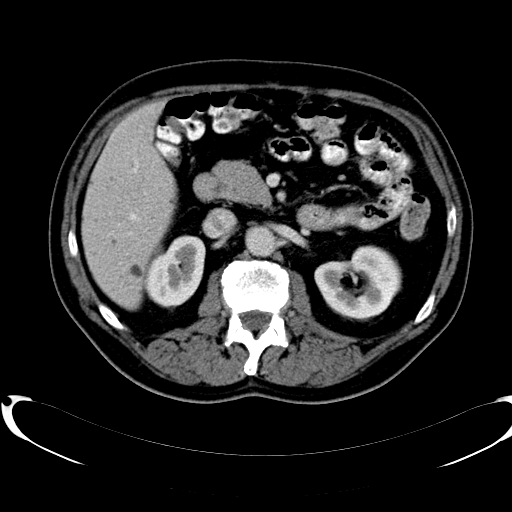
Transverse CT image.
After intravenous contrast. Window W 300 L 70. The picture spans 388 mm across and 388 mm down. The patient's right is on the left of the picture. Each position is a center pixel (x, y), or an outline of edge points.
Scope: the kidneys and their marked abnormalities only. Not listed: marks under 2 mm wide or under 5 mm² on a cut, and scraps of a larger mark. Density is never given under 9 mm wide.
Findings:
Right kidney tissue: outline (182, 236) (194, 236) (195, 238) (201, 240) (205, 244) (206, 256) (202, 280) (199, 283) (195, 292) (182, 304) (176, 306) (164, 306) (157, 304) (150, 297) (148, 283) (146, 282) (150, 265) (161, 252) (165, 252) (168, 250) (168, 248) (173, 243) (174, 240) (181, 238); the slice crosses its upper pole. Left kidney tissue: outline (362, 247) (375, 247) (383, 249) (392, 257) (397, 266) (399, 267) (400, 288) (395, 294) (395, 296) (392, 298) (391, 304) (383, 313) (367, 319) (356, 319) (339, 314) (337, 311) (335, 311) (332, 307) (327, 304) (322, 296) (321, 291) (318, 288) (317, 283) (315, 282) (314, 274) (318, 267) (320, 267) (322, 264) (329, 263) (330, 261) (350, 261) (356, 249), at the level of its upper pole.
No lesion is recorded in either kidney on this cut.